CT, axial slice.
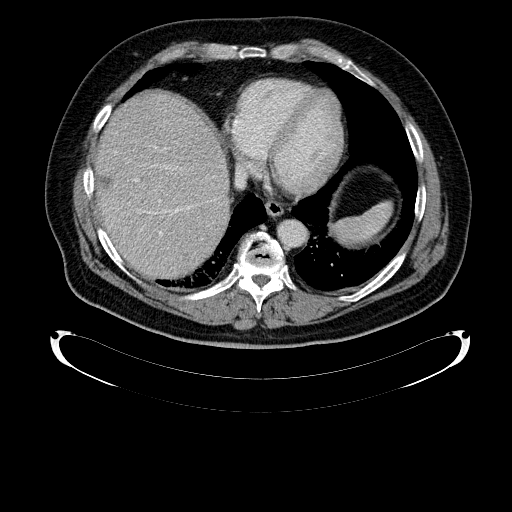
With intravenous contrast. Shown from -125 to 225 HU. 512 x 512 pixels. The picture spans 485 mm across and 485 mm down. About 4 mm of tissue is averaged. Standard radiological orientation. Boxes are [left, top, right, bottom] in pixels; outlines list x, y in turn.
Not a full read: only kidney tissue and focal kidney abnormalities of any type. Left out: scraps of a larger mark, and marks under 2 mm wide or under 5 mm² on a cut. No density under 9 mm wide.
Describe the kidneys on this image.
No kidney is on this slice, which lies about 7 cm above the level of the kidneys.